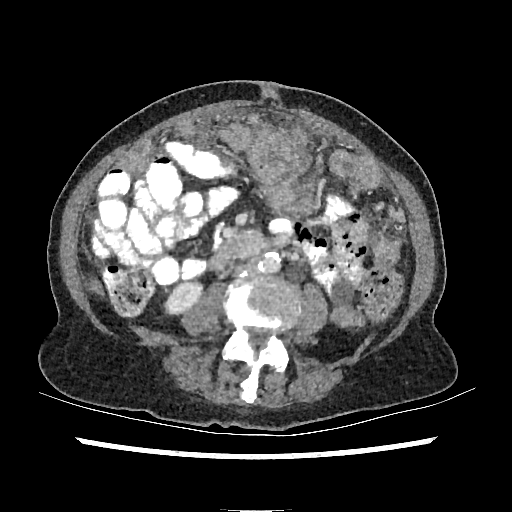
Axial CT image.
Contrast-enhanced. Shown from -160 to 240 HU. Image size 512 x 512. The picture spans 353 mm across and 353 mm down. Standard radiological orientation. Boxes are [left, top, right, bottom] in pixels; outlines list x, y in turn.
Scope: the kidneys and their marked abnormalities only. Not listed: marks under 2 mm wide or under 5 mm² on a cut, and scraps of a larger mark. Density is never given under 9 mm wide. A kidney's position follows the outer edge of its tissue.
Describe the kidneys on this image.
The right renal parenchyma is at [165, 280, 205, 314], at the level of its lower pole. The left kidney is not seen on this cut.
The right kidney shows no marked abnormality here.